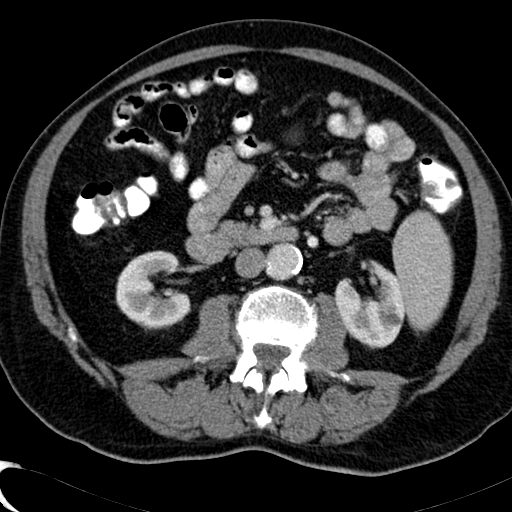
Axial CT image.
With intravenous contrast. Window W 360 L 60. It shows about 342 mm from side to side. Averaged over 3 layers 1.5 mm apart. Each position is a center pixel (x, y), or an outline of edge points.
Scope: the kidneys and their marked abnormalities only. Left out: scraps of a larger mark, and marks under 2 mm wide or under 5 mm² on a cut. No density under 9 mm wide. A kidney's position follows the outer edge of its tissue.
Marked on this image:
Right kidney tissue: outline (155, 251) (164, 251) (166, 253) (174, 254) (172, 255) (177, 257) (178, 268) (175, 271) (161, 271) (157, 274) (152, 275) (150, 278) (151, 283) (153, 284) (153, 292) (151, 293) (151, 294) (154, 296) (160, 296) (160, 298) (168, 298) (169, 296) (177, 292) (184, 293) (189, 298) (190, 305) (189, 311) (183, 319) (179, 320) (174, 325) (167, 326) (166, 328) (147, 328) (141, 323) (135, 322) (121, 311) (120, 306) (117, 302) (118, 278) (120, 277) (121, 272) (124, 270) (124, 268) (136, 257) (146, 255) (148, 252). Left kidney tissue: outline (370, 263) (384, 268) (394, 275) (400, 285) (402, 292) (404, 314) (403, 320) (396, 314) (389, 315) (386, 317) (386, 319) (390, 324) (401, 324) (401, 328) (395, 340) (384, 347) (370, 347) (349, 333) (340, 314) (339, 306) (337, 304) (335, 297) (335, 290) (337, 288) (338, 283) (344, 280) (349, 280) (356, 291) (359, 293) (359, 298) (363, 303) (371, 303) (374, 301) (378, 302) (381, 299) (380, 287) (382, 284); the slice crosses its interpolar region.
| Finding and side | Description | Size on this cut | Attenuation | Position |
|---|---|---|---|---|
| abnormality, left kidney | lateral part | 10 x 8 mm | - | center (393, 319) |
No focal abnormality is marked in the right kidney on this image.